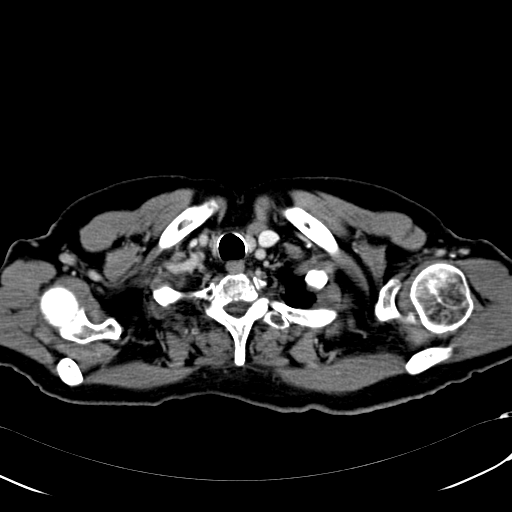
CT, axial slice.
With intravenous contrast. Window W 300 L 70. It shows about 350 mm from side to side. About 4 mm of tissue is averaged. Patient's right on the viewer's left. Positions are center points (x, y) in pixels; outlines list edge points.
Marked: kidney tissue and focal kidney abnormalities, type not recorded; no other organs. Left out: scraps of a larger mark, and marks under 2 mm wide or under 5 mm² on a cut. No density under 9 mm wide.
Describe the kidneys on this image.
The slice lies above the level of the kidneys, by about 26 cm; no kidney tissue is cut.